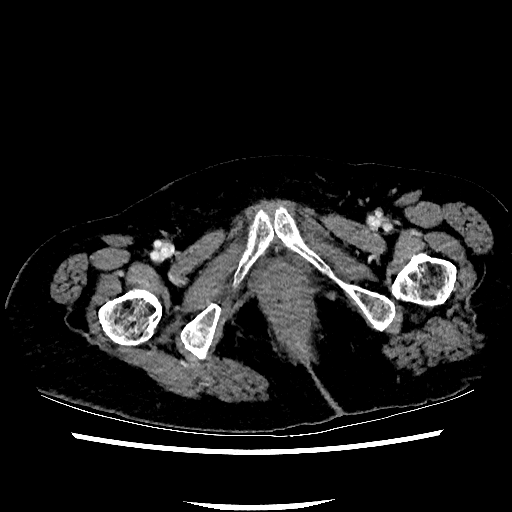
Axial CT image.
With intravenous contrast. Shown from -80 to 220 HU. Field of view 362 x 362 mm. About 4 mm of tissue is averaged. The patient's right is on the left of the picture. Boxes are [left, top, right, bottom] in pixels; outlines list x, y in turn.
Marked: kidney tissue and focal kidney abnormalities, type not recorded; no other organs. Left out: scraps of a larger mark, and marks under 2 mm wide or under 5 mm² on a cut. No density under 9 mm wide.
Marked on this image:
This slice is about 19 cm below the level of the kidneys and shows no kidney.